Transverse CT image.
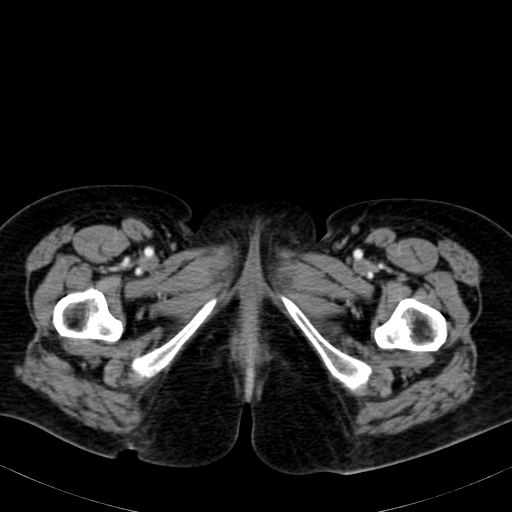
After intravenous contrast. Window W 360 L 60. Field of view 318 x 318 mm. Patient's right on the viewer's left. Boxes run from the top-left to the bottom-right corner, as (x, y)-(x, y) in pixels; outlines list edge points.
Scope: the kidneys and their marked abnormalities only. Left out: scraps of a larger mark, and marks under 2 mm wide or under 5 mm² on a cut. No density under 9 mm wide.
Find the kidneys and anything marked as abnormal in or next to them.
The slice lies below the level of the kidneys, by about 24 cm; no kidney tissue is cut.